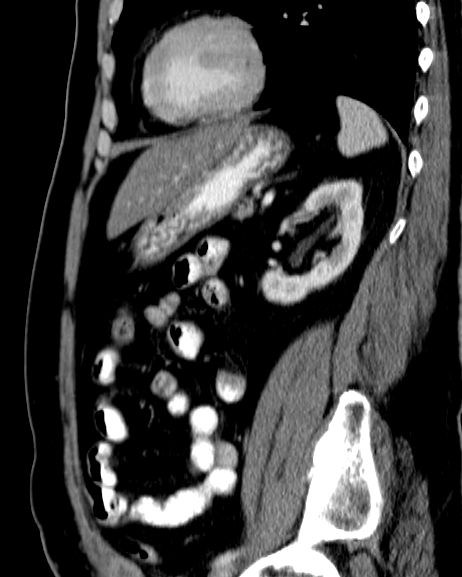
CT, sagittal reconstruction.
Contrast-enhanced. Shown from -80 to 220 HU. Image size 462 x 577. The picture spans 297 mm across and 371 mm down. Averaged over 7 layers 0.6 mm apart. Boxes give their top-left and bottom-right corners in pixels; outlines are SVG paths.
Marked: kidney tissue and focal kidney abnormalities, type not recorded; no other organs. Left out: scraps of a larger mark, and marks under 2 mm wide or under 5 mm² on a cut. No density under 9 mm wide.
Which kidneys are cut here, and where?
Left kidney tissue: outline M335 180H357L361 187V240L352 261L345 271L338 275L326 286L320 287L304 295L298 302L291 304H282L271 301L263 289L262 279L267 273L275 272L285 274L290 277L294 275L304 276L324 257L330 256L341 241L342 214L337 208H321L320 212L302 209L305 202L310 197L313 196L319 187Z.
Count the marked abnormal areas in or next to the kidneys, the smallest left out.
None.
The left kidney shows no marked lesion here.